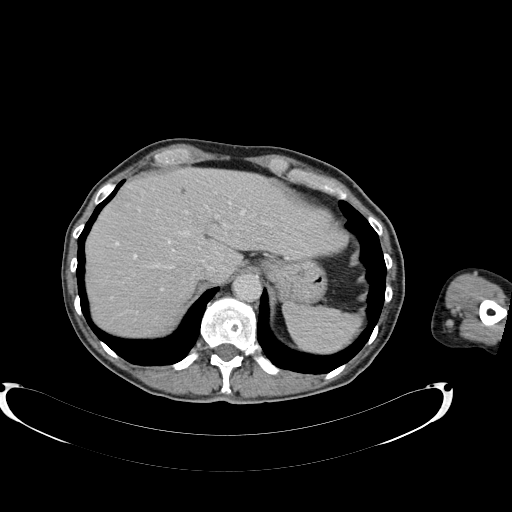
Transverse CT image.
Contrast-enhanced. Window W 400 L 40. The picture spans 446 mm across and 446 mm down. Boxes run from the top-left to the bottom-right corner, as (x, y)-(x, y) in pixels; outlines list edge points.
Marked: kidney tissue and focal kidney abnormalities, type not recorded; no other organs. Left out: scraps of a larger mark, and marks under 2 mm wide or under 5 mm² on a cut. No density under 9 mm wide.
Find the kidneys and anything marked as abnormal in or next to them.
This slice is less than 3 cm above the level of the kidneys and shows no kidney.